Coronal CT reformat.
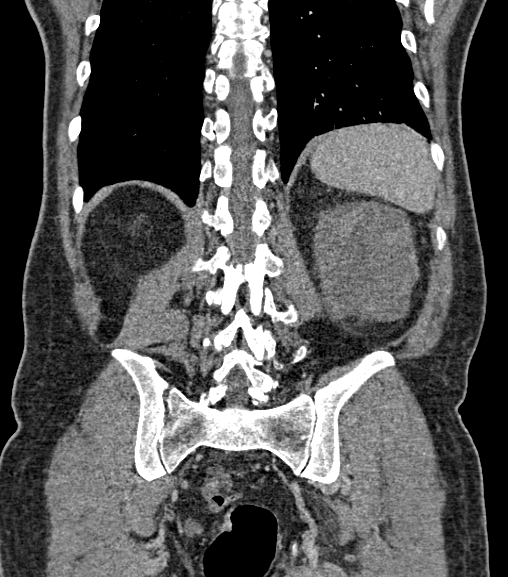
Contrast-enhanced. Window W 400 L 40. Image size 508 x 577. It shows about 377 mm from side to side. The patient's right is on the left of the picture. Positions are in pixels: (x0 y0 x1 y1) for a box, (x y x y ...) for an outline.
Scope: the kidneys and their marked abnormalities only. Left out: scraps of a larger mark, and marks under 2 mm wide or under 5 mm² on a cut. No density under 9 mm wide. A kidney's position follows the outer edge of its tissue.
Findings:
No right kidney on this image. Left kidney tissue: (312 200 418 323).
Left renal focal abnormality, at (372 314 389 321); only its edge is cut here.